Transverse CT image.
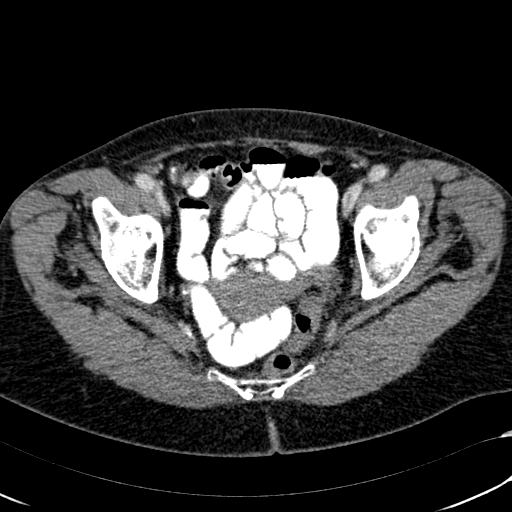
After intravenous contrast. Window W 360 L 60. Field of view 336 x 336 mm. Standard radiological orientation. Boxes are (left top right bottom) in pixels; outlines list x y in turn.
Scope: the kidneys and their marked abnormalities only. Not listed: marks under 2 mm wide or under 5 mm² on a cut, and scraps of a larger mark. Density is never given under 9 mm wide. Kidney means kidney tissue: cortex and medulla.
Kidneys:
No kidney is on this slice, which lies roughly 13 cm below the level of the kidneys.